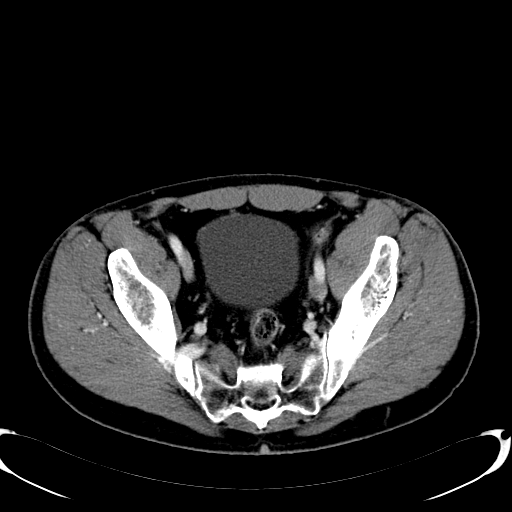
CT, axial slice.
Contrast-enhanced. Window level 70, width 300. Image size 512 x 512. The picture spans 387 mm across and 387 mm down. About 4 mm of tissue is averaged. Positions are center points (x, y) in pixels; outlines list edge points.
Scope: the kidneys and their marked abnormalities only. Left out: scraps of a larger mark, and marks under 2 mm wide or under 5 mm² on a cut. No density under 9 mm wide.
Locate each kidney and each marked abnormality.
This slice is about 17 cm below the level of the kidney and shows no kidney.